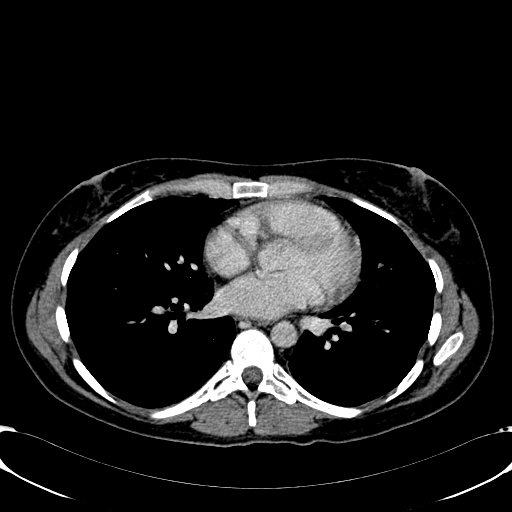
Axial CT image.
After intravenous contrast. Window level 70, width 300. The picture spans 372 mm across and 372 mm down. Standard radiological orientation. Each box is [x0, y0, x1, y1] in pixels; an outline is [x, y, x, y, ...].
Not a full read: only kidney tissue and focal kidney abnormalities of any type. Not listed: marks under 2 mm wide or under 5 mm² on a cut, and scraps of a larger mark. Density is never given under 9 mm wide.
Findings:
This slice is roughly 8 cm above the level of the kidneys and shows no kidney.